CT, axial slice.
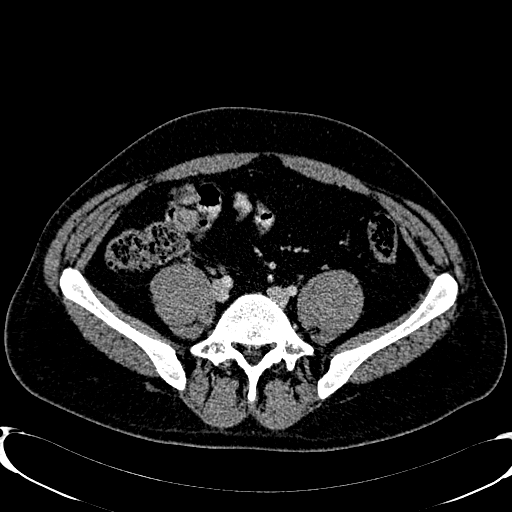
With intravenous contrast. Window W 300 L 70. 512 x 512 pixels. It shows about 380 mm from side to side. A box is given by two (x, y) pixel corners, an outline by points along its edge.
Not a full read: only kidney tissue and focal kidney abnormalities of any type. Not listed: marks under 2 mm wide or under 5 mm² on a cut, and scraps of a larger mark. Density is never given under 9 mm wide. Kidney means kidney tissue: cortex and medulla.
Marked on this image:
No kidney is on this slice, which lies roughly 10 cm below the level of the kidneys.